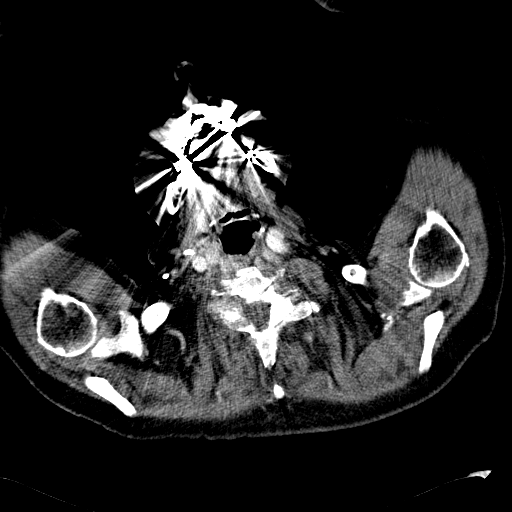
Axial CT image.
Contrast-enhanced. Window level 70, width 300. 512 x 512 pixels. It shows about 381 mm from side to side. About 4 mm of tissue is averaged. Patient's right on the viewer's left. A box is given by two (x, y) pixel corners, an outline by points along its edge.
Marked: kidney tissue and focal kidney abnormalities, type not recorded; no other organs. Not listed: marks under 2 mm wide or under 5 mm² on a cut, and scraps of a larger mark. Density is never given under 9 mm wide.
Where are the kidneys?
The slice lies above the level of the kidneys, by about 22 cm; no kidney tissue is cut.
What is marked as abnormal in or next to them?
None.